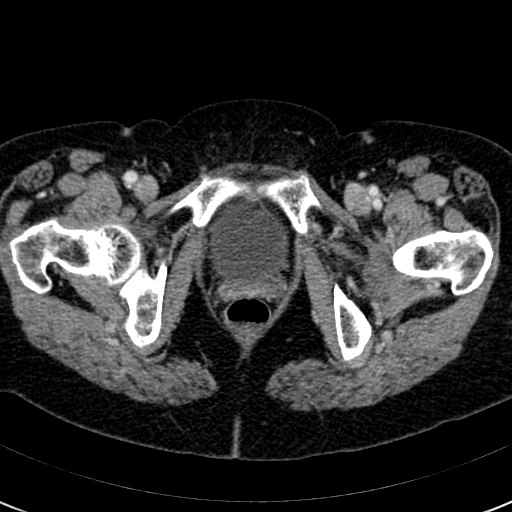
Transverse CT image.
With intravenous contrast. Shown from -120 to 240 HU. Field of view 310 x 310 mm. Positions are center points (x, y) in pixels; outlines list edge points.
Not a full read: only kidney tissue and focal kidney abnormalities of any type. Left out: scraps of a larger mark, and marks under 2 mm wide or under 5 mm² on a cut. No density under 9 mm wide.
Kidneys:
No kidney is on this slice, which lies roughly 22 cm below the level of the kidneys.